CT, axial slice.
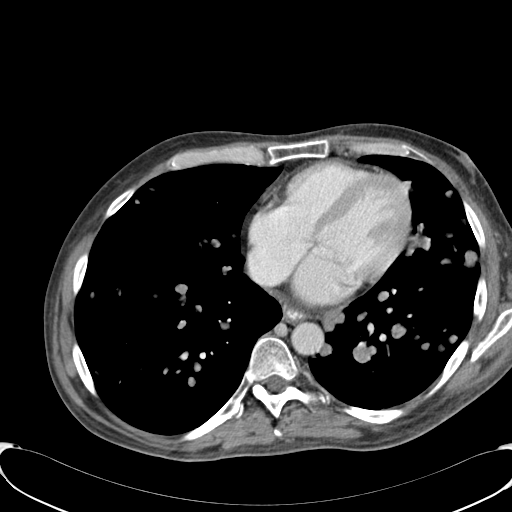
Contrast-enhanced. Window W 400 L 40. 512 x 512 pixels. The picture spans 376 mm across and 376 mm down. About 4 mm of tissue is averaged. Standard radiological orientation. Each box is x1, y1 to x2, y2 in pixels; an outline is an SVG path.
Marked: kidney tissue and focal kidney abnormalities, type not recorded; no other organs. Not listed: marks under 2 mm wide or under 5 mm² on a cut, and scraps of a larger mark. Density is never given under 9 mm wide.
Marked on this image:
No kidney is on this slice, which lies roughly 10 cm above the level of the kidneys.